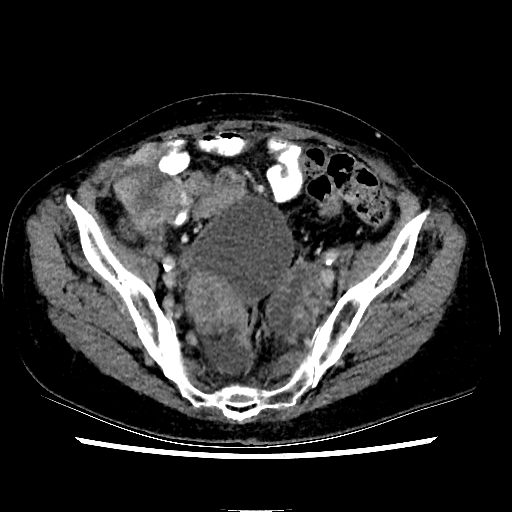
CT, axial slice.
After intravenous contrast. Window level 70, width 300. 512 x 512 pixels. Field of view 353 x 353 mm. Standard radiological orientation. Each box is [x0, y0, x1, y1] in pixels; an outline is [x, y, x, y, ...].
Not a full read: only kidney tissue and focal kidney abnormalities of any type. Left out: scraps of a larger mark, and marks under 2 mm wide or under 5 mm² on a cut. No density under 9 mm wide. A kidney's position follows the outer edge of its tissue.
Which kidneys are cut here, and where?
No kidney is on this slice, which lies about 9 cm below the level of the kidneys.
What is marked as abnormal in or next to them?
None.